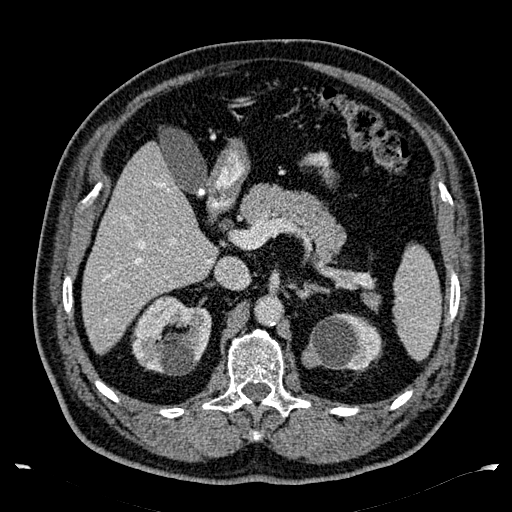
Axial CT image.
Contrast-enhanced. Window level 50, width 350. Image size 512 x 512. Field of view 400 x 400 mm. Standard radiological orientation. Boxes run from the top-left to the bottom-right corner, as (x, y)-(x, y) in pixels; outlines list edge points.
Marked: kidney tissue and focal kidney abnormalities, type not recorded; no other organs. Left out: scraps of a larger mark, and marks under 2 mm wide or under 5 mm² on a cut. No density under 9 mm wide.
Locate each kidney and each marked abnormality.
Right kidney tissue: outline (164, 298) (172, 298) (187, 308) (203, 309) (207, 313) (208, 312) (211, 317) (211, 330) (209, 341) (207, 343) (205, 351) (196, 360) (194, 352) (191, 349) (182, 344) (176, 344) (178, 339) (188, 331) (188, 328) (184, 325) (167, 328) (163, 332) (162, 337) (166, 342) (169, 342) (170, 345) (164, 348) (160, 355) (159, 361) (162, 371) (161, 373) (141, 363) (135, 354) (133, 344) (137, 339) (135, 336) (135, 330) (140, 319) (155, 302), cut through its upper pole. Left kidney tissue: outline (340, 313) (359, 314) (363, 316) (374, 328) (381, 342) (381, 349) (378, 355) (363, 369) (343, 369) (353, 360) (359, 343) (359, 338) (355, 329) (346, 320) (338, 317), cut through its upper pole.
[{"finding": "abnormality", "kidney": "right", "site": "lateral part", "size": "6 x 4 mm", "location": "(130, 334)-(138, 344)"},
{"finding": "abnormality", "kidney": "right", "site": "posterior part", "size": "30 x 27 mm", "density": "about 10 HU inside, close to water in density", "location": "(158, 343)-(197, 378)"},
{"finding": "abnormality", "kidney": "left", "site": "medial part", "size": "50 x 40 mm", "density": "average density 10 HU, darker than the nearby kidney tissue (about 110 HU)", "location": "outline (332, 317) (341, 317) (347, 320) (355, 328) (358, 334) (359, 344) (353, 361) (349, 365) (341, 368) (330, 368) (323, 364) (315, 368) (304, 367) (301, 360) (301, 353) (311, 345) (313, 332) (316, 326) (319, 322)"}]